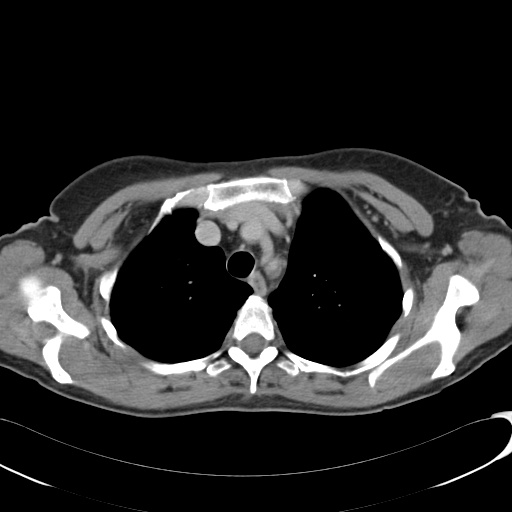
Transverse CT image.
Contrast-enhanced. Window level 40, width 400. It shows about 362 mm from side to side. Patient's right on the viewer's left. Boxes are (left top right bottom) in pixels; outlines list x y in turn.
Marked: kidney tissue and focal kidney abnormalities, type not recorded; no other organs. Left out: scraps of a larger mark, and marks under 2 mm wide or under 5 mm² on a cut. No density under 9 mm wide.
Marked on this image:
The slice lies above the level of the kidneys, by about 18 cm; no kidney tissue is cut.